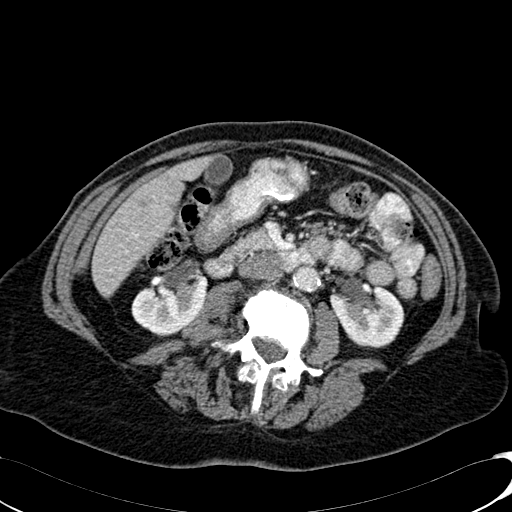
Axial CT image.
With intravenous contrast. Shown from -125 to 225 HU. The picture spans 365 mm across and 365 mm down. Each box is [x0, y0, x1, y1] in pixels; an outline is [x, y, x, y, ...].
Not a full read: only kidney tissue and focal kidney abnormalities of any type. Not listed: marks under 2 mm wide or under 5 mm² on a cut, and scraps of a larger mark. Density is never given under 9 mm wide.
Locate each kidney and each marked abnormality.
Right kidney tissue: [130, 270, 208, 337]. Left kidney [329, 286, 406, 350].
No focal abnormality is recorded in either kidney on this cut.